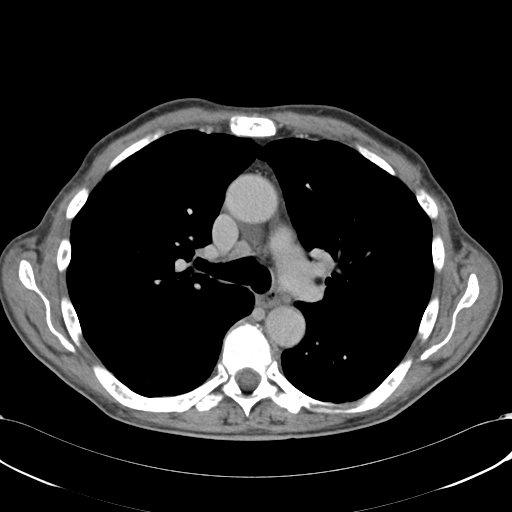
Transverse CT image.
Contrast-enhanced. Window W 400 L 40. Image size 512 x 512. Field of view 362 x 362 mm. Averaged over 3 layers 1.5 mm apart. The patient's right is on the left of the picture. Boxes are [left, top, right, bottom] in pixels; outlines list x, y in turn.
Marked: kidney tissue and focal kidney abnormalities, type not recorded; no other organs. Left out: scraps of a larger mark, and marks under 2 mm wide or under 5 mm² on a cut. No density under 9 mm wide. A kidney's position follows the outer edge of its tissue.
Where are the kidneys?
The slice lies above the level of the kidneys, by roughly 17 cm; no kidney tissue is cut.
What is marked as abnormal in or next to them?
None.